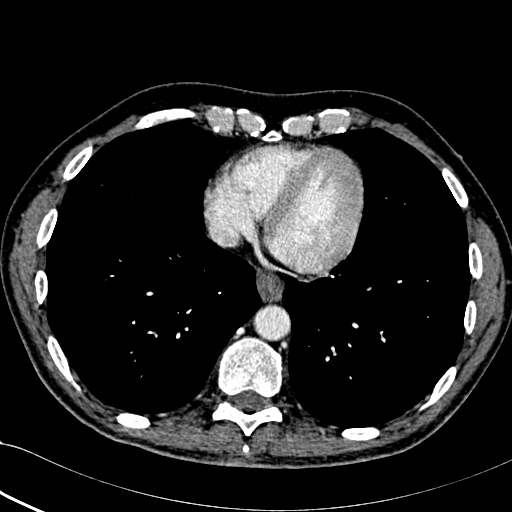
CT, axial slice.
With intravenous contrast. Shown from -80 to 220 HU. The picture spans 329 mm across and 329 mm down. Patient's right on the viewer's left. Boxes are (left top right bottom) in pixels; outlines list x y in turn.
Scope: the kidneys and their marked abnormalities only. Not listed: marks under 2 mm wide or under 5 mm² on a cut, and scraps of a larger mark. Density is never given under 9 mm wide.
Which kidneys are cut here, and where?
The slice lies above the level of the kidney, by roughly 7 cm; no kidney tissue is cut.
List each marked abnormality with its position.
None.